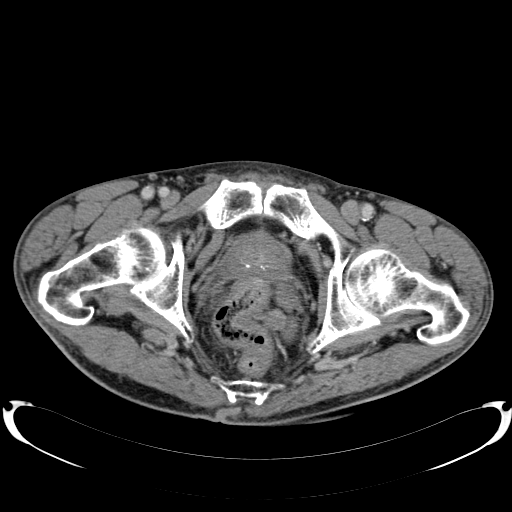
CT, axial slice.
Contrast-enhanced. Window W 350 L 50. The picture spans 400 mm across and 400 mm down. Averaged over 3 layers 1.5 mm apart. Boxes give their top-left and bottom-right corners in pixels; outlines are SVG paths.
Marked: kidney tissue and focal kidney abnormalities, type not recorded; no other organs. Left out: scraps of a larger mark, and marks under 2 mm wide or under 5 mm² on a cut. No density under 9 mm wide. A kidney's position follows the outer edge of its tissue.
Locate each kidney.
No kidney is on this slice, which lies about 16 cm below the level of the kidneys.
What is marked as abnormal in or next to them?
None.